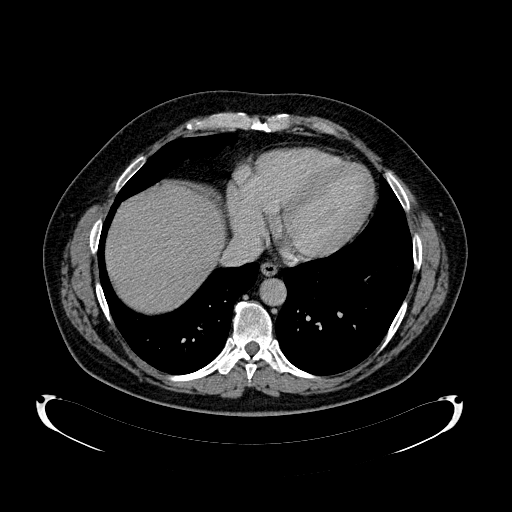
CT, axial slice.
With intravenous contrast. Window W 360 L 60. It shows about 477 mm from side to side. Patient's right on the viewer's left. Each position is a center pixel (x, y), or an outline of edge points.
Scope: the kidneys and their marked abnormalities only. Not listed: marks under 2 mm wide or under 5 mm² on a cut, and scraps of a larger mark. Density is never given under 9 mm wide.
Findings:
The slice lies above the level of the kidneys, by about 8 cm; no kidney tissue is cut.